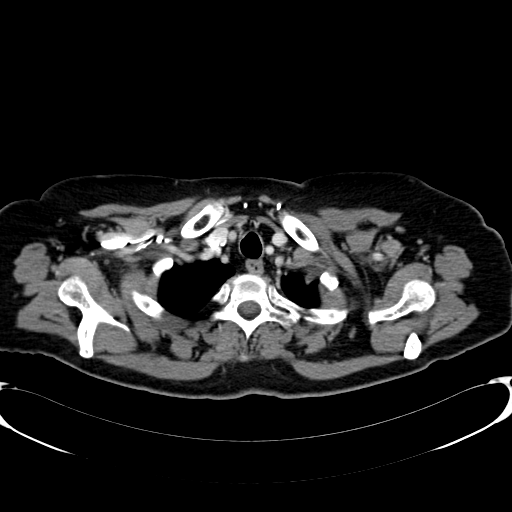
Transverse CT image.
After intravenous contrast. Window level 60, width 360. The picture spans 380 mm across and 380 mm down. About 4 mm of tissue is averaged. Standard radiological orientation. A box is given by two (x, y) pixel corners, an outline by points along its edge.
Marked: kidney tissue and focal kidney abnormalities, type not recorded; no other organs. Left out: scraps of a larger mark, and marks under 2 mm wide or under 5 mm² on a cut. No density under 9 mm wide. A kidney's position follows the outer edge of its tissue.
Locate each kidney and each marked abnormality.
This slice is about 25 cm above the level of the kidney and shows no kidney.